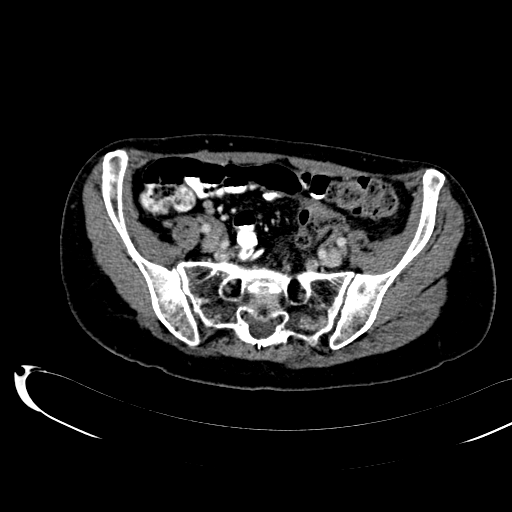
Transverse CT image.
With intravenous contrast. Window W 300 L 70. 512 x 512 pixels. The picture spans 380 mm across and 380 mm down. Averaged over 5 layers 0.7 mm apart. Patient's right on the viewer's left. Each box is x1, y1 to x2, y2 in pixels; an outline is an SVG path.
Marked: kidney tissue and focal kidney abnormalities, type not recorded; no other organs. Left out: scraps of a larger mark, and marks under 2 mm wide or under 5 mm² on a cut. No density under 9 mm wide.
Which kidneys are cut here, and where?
This slice is roughly 10 cm below the level of the kidneys and shows no kidney.
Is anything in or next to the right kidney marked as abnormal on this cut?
No.
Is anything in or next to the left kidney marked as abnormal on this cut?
No.